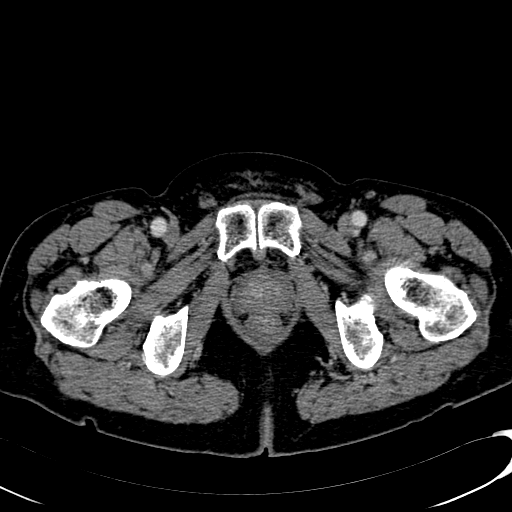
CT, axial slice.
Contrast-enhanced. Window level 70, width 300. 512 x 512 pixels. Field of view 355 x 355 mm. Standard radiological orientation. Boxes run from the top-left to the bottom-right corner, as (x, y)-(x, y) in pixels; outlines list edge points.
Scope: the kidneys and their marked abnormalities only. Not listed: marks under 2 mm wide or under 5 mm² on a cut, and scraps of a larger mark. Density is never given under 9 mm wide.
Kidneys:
No kidney is on this slice, which lies roughly 19 cm below the level of the kidneys.